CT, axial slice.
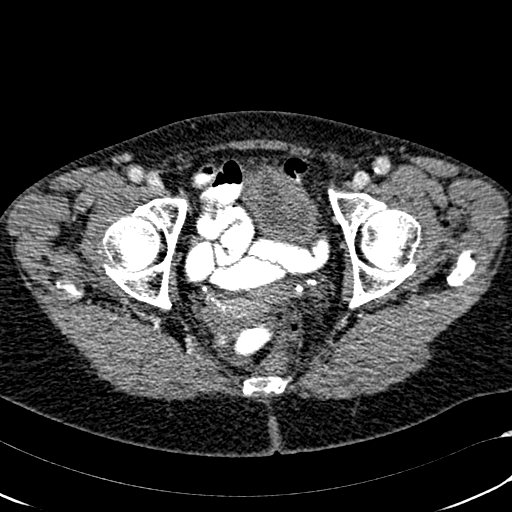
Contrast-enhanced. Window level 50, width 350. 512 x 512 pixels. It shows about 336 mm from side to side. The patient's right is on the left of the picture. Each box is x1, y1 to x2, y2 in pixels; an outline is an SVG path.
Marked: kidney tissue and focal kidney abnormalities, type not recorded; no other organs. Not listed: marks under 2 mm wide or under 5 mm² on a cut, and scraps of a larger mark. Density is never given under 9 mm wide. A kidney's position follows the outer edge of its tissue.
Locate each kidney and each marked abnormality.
No kidney is on this slice, which lies about 15 cm below the level of the kidneys.